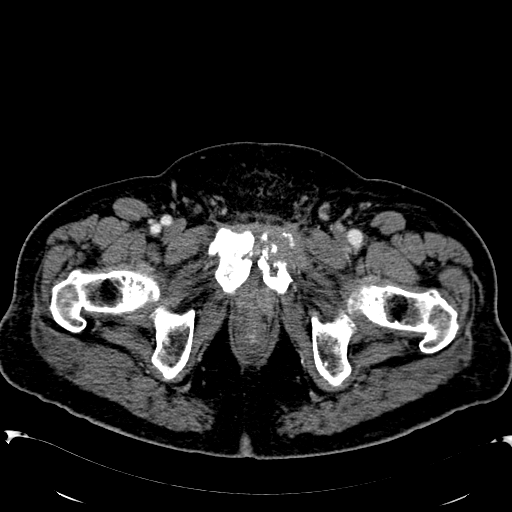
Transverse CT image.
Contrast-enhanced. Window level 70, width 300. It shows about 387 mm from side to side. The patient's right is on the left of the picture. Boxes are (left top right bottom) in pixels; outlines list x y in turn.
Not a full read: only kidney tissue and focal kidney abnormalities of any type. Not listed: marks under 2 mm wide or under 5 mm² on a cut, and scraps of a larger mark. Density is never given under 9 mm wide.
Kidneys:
No kidney is on this slice, which lies roughly 21 cm below the level of the kidneys.